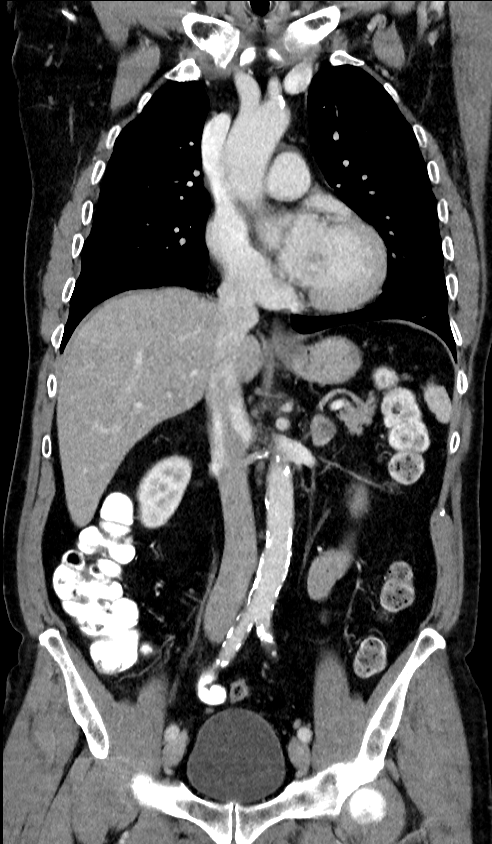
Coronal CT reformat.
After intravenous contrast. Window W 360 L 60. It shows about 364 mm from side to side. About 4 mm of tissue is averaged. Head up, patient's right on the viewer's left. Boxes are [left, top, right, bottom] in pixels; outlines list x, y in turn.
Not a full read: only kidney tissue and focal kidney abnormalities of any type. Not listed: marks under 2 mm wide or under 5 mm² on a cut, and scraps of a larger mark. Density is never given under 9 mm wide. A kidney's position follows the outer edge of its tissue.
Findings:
Right kidney tissue: outline [171, 457, 181, 457, 189, 462, 189, 482, 185, 488, 181, 501, 172, 517, 165, 525, 151, 530, 146, 528, 142, 524, 139, 517, 138, 489, 142, 480, 155, 464, 161, 460, 168, 459]. Left kidney tissue: outline [360, 489, 363, 490, 365, 494, 365, 504, 363, 506, 362, 510, 355, 513, 353, 511, 351, 504, 353, 502, 356, 492].
No focal abnormality is marked in either kidney on this image.